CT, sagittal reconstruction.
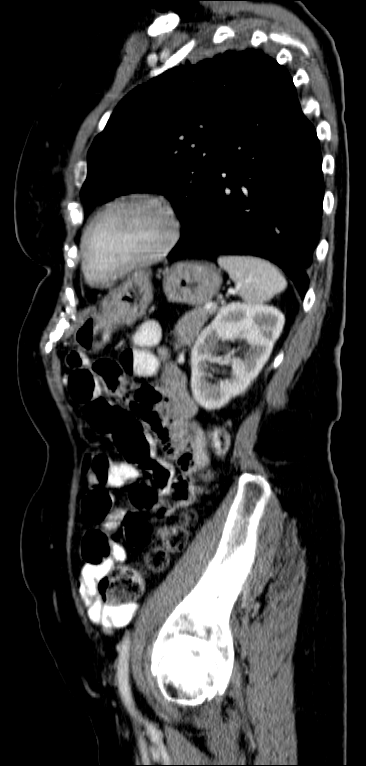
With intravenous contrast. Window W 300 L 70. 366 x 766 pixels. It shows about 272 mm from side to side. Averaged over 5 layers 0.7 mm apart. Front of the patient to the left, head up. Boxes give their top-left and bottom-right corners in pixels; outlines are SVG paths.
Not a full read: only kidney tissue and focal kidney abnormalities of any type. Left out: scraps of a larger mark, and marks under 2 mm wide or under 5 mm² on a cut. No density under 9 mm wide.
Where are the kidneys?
Left kidney x1=189 y1=300 x2=287 y2=413.
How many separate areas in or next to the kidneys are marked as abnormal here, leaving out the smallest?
None.
The left kidney shows no marked abnormality here.